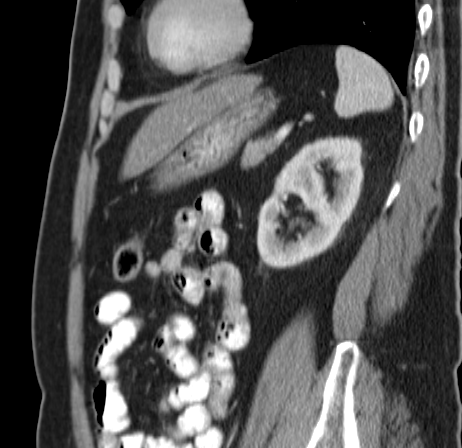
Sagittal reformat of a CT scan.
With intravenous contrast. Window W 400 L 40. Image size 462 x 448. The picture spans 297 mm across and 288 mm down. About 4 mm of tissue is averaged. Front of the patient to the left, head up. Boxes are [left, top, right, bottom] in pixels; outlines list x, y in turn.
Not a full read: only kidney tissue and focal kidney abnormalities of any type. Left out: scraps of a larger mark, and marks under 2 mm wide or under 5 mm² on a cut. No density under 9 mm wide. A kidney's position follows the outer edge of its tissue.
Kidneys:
Left kidney tissue: [255, 135, 365, 270].